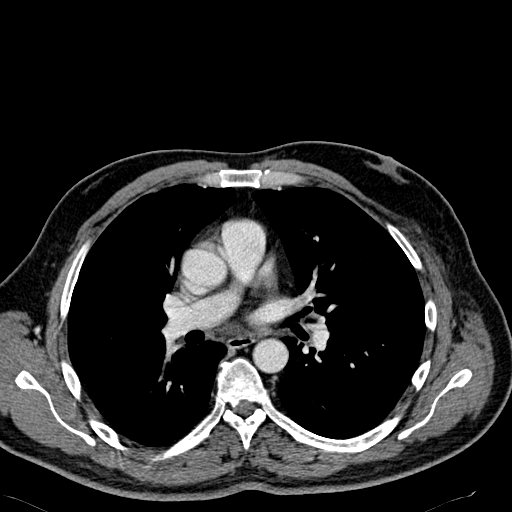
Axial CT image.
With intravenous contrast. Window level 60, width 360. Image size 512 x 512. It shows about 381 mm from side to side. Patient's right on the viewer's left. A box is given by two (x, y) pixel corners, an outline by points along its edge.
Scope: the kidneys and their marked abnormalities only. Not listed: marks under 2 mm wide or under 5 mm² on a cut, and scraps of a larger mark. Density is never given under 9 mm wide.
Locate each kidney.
This slice is roughly 14 cm above the level of the kidneys and shows no kidney.
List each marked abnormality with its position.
None.